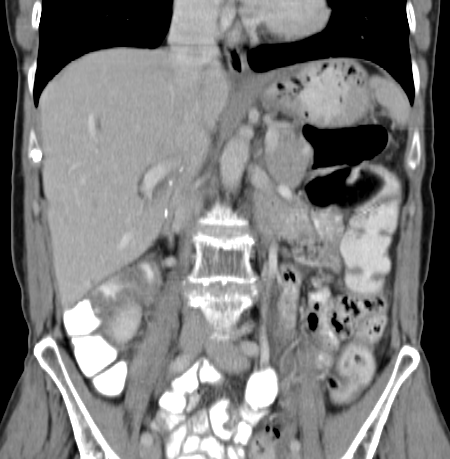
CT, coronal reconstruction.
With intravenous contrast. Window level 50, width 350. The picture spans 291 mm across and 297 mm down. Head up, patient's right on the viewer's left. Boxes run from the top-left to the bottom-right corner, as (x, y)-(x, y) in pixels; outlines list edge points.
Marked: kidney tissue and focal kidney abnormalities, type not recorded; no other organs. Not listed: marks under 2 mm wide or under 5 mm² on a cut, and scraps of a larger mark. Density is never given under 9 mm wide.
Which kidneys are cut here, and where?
Right kidney (103, 297)-(144, 345). The left kidney is not seen on this cut.
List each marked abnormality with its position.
No focal abnormality is recorded in the right kidney on this cut.